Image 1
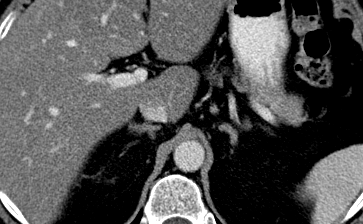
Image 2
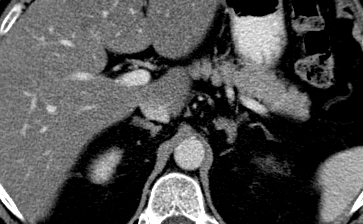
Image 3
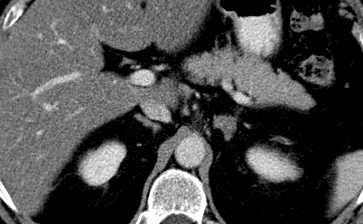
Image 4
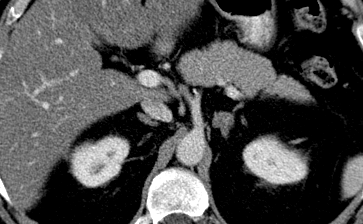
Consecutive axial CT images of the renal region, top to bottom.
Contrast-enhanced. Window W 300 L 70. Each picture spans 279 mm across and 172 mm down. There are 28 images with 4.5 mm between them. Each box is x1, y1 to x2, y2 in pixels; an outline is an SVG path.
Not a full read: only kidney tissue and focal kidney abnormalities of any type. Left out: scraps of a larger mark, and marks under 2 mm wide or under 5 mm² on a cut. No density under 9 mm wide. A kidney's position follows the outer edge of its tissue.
The right kidney comes into view on image 2. The left kidney comes into view on image 3. Image 3: right kidney x1=78 y1=139 x2=128 y2=188 and left kidney x1=245 y1=146 x2=301 y2=184. Images 1 to 4: no abnormality recorded.
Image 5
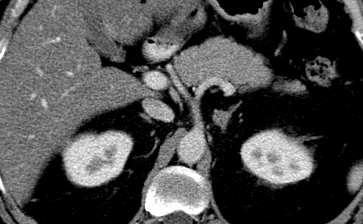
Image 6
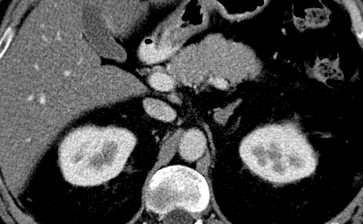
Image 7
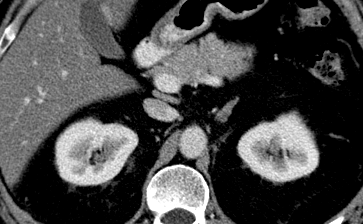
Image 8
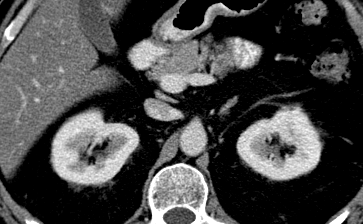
Image 6: right kidney x1=56 y1=124 x2=138 y2=188 and left kidney x1=238 y1=121 x2=318 y2=186.
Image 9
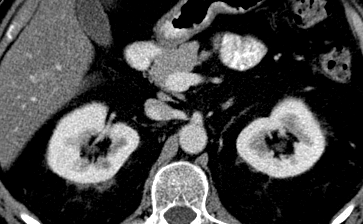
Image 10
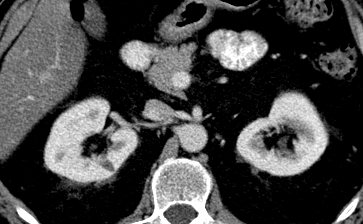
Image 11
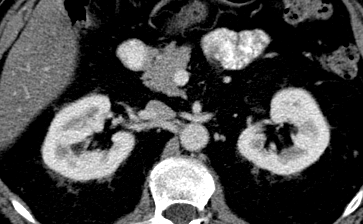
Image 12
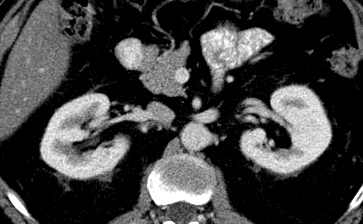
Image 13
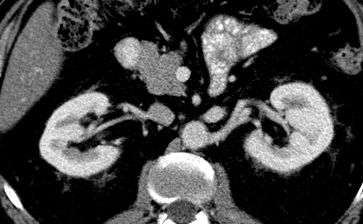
Image 12: right kidney x1=38 y1=91 x2=132 y2=182 and left kidney x1=238 y1=84 x2=333 y2=175. Abnormality of the right kidney, posteromedial part, at the junction of the interpolar region and upper pole, 13 x 8 mm, on images 9 to 10, widest on image 10 at x1=99 y1=158 x2=116 y2=173.
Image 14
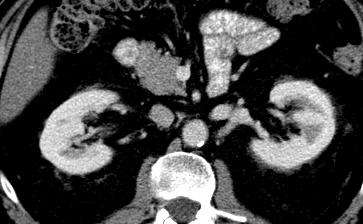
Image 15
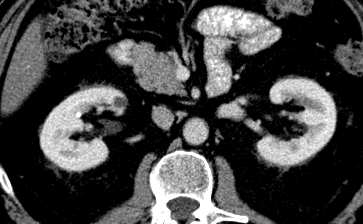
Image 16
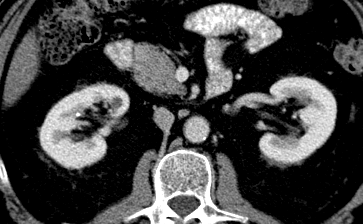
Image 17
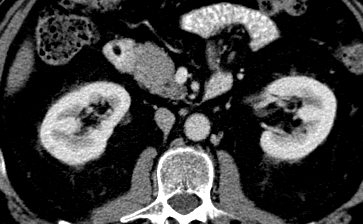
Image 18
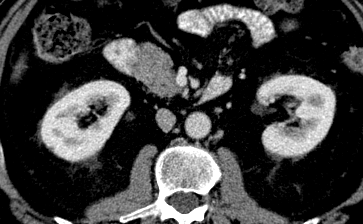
Image 14: right kidney x1=37 y1=87 x2=121 y2=177 and left kidney x1=250 y1=80 x2=337 y2=170. 11 x 10 mm abnormality of the right kidney, anteromedial part, at the junction of the lower pole and interpolar region, on images 15 to 16, widest on image 15 at x1=112 y1=95 x2=128 y2=110; average density 20 HU, darker than the nearby kidney tissue (about 145 HU). 6 x 4 mm abnormality of the right kidney, posterolateral part, at the junction of the lower pole and interpolar region, on image 18 at x1=48 y1=145 x2=56 y2=153.
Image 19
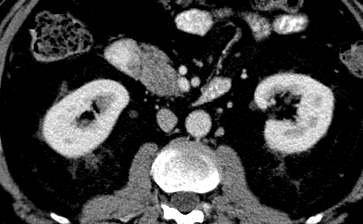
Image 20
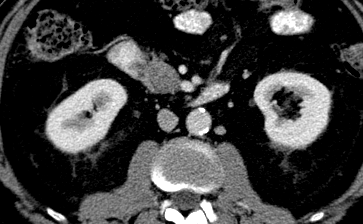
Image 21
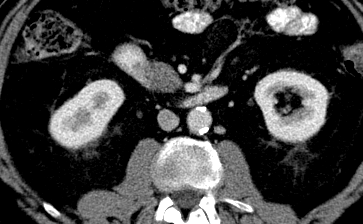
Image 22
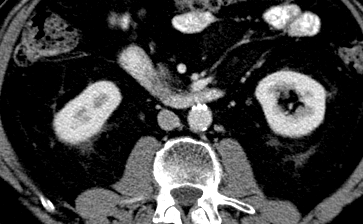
Image 21: right kidney x1=48 y1=77 x2=126 y2=150 and left kidney x1=253 y1=69 x2=329 y2=143.
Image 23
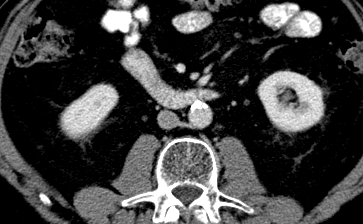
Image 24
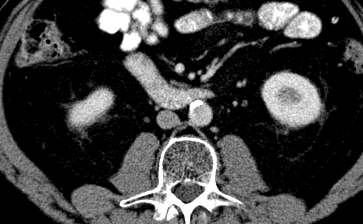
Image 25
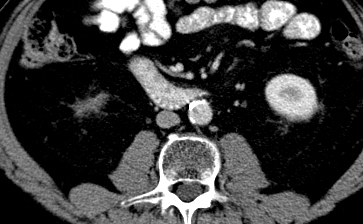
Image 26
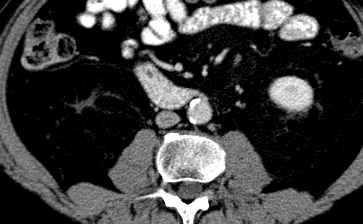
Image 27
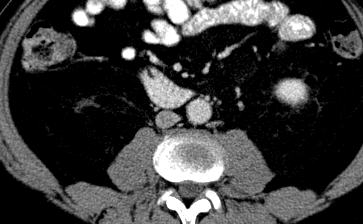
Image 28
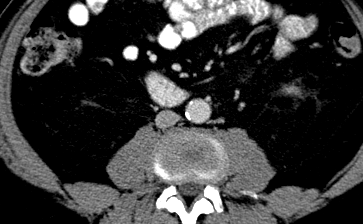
On image 24, right kidney x1=67 y1=87 x2=115 y2=130 and left kidney x1=260 y1=71 x2=322 y2=127. No abnormality is marked on images 23 to 28. The right kidney ends on image 24. The left kidney ends on image 27.
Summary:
The right kidney measures about 12.5 cm from pole to pole (tissue volume about 210 mL), with three marked abnormalities.
The left kidney measures about 13.5 cm from pole to pole (tissue volume about 210 mL), with no marked abnormalities.